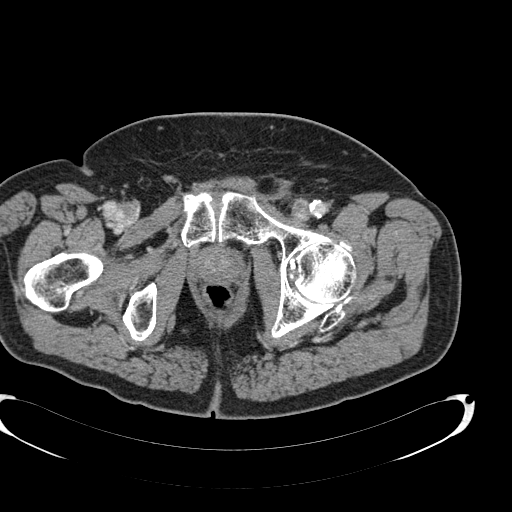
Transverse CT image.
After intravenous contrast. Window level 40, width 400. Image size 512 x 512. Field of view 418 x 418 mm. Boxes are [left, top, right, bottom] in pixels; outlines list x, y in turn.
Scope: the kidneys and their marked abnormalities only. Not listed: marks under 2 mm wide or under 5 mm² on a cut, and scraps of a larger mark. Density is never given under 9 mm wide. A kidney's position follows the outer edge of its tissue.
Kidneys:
This slice is about 16 cm below the level of the kidneys and shows no kidney.